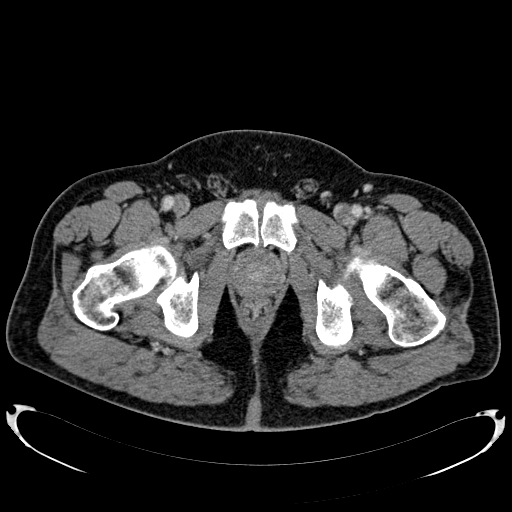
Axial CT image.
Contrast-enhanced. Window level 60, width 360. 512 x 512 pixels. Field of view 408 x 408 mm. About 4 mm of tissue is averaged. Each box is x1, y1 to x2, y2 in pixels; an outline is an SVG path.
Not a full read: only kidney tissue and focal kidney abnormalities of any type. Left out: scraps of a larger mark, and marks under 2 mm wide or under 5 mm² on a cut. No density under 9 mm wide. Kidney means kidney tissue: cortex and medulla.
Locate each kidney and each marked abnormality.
No kidney is on this slice, which lies roughly 17 cm below the level of the kidneys.